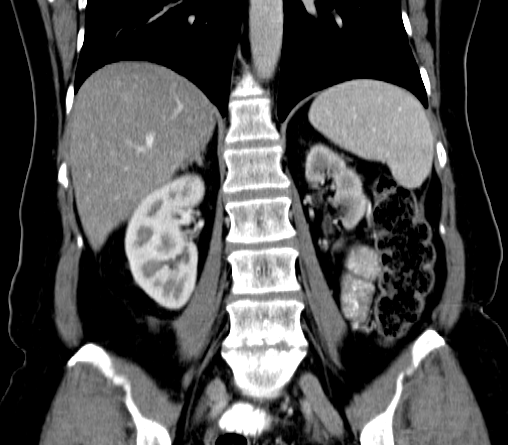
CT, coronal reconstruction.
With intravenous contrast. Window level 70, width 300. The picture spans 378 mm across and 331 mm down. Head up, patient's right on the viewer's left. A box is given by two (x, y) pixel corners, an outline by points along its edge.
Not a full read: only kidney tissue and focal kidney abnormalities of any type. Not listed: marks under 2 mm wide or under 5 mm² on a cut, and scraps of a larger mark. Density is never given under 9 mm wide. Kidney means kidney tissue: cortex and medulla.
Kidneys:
Right kidney (123, 173)-(205, 311). Left kidney (303, 142)-(369, 233).
No focal lesion is recorded in either kidney on this cut.